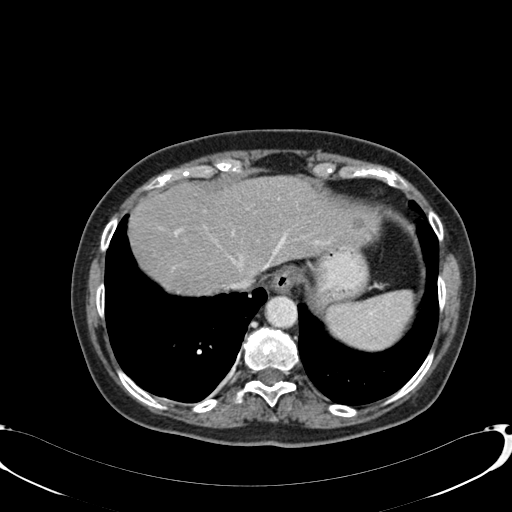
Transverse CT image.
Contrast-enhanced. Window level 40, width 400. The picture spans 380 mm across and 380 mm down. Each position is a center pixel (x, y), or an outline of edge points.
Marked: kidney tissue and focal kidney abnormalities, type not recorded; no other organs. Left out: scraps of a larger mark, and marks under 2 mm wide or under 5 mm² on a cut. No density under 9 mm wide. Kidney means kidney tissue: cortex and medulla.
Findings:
No kidney is on this slice, which lies roughly 4 cm above the level of the kidneys.